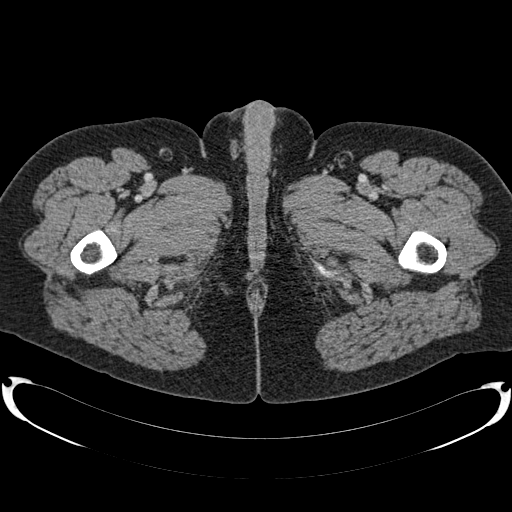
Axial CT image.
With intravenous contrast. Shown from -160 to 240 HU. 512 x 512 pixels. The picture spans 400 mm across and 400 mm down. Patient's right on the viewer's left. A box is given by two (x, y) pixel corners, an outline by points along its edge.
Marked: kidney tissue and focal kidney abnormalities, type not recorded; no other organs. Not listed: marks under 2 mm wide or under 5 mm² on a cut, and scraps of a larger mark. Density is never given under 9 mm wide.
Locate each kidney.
The slice lies below the level of the kidneys, by roughly 27 cm; no kidney tissue is cut.
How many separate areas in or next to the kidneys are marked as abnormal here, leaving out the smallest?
None.